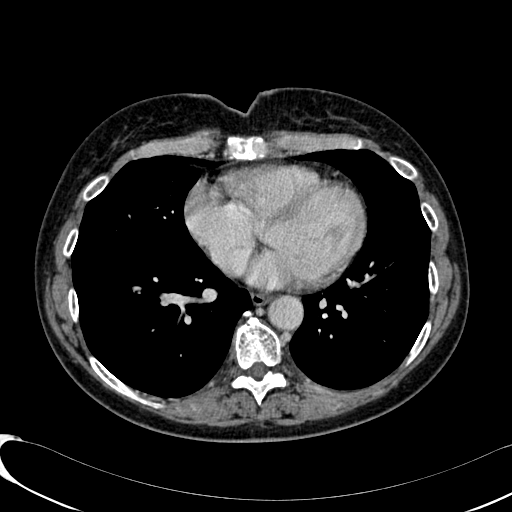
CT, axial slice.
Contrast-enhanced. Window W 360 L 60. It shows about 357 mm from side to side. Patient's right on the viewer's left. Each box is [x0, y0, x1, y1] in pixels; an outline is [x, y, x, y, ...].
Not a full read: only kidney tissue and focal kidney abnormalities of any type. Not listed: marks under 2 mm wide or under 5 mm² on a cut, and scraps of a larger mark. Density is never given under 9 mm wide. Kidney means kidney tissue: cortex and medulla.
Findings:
No kidney is on this slice, which lies roughly 9 cm above the level of the kidneys.